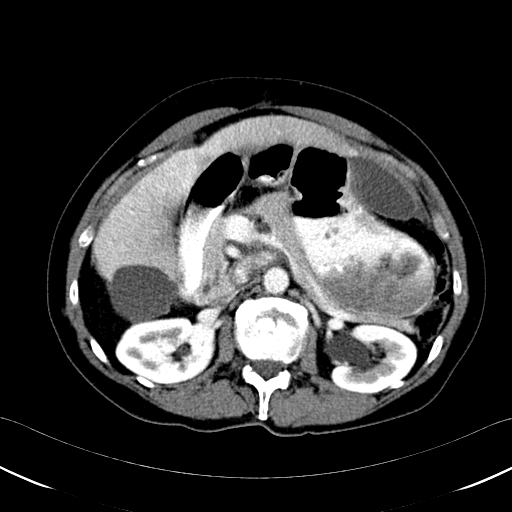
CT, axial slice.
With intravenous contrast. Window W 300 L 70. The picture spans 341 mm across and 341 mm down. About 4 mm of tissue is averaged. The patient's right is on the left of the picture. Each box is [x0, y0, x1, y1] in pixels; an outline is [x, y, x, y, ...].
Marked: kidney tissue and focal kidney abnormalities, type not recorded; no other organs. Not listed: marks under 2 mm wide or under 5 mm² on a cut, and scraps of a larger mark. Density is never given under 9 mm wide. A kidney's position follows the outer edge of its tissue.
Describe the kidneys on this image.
Right kidney [114, 316, 217, 386]; the slice crosses its middle third. The left renal parenchyma is at [330, 323, 419, 395], cut through its middle third.
No focal abnormality is marked in either kidney on this image.